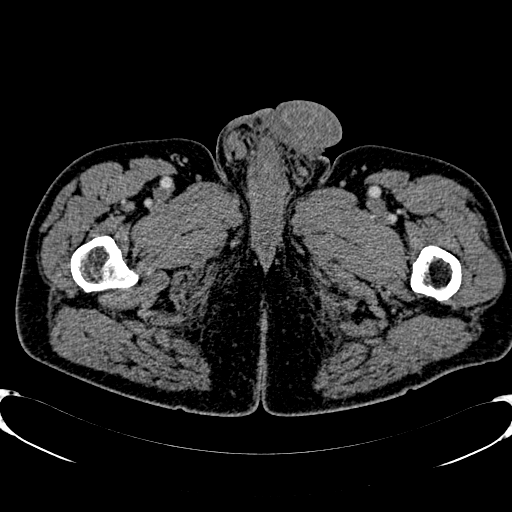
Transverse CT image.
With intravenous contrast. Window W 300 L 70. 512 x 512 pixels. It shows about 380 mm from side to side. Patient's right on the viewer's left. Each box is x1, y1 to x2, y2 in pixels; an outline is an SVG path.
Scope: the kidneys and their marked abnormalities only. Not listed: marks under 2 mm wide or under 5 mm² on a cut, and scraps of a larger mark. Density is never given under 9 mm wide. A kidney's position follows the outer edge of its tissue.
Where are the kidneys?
No kidney is on this slice, which lies roughly 24 cm below the level of the kidneys.
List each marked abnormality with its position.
None.